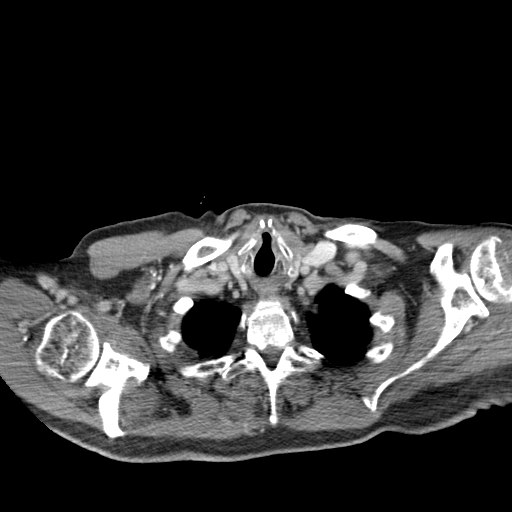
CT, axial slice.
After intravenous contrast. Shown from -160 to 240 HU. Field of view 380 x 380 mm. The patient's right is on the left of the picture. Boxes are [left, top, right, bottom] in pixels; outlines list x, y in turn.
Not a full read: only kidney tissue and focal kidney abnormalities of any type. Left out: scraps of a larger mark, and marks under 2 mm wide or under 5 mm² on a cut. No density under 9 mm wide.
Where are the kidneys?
No kidney is on this slice, which lies about 26 cm above the level of the kidney.
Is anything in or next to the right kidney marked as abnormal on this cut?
No.
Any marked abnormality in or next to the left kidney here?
No.